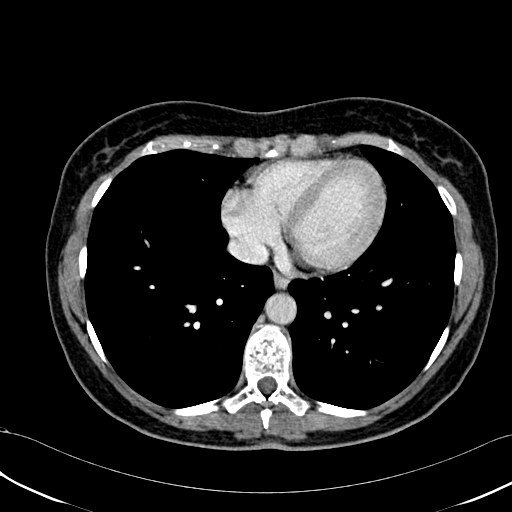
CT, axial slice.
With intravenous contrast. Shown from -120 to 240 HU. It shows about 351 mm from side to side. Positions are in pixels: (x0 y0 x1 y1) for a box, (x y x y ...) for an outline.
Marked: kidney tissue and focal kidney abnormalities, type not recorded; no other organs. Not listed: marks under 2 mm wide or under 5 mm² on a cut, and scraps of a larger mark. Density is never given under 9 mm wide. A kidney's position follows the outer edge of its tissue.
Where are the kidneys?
No kidney is on this slice, which lies roughly 6 cm above the level of the kidneys.
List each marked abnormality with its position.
None.